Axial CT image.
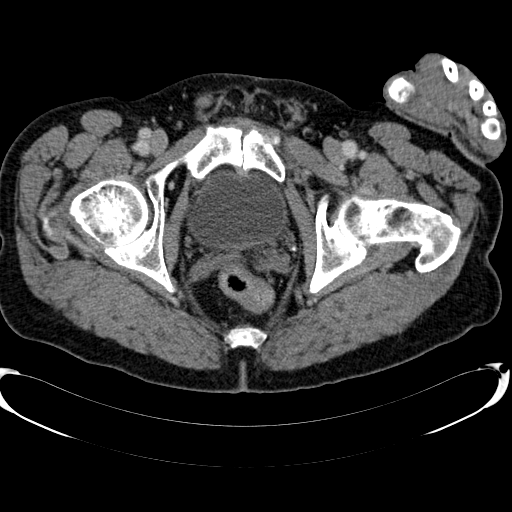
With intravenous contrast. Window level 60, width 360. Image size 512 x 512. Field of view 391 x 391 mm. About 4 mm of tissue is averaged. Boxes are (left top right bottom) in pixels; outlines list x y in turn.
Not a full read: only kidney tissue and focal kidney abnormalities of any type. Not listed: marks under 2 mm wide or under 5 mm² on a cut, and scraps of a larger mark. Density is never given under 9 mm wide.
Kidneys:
This slice is roughly 18 cm below the level of the kidneys and shows no kidney.